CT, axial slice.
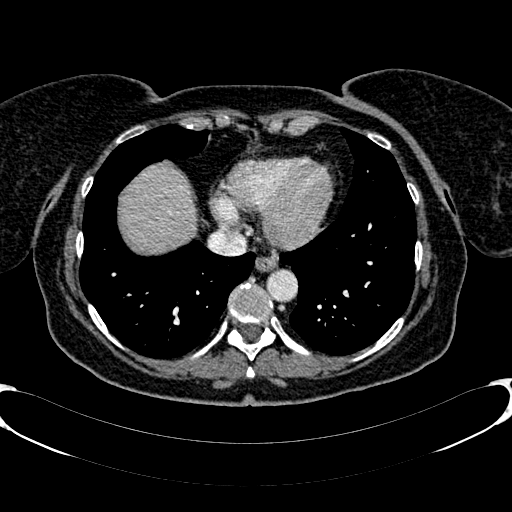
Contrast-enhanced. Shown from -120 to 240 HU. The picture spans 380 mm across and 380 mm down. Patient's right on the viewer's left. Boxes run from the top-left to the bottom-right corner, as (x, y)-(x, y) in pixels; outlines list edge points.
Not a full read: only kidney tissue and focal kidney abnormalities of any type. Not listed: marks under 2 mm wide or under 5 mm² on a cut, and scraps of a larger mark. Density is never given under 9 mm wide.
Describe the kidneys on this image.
This slice is about 8 cm above the level of the kidney and shows no kidney.